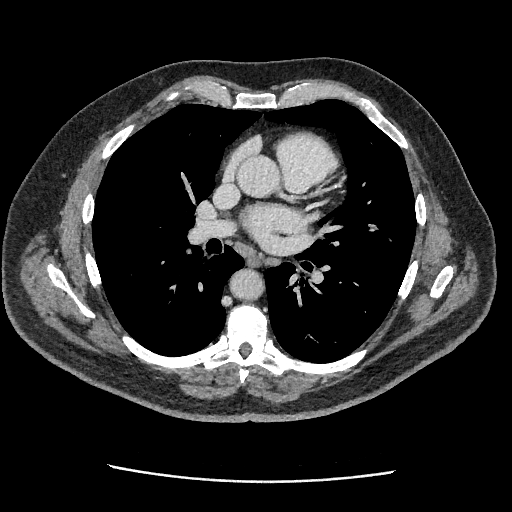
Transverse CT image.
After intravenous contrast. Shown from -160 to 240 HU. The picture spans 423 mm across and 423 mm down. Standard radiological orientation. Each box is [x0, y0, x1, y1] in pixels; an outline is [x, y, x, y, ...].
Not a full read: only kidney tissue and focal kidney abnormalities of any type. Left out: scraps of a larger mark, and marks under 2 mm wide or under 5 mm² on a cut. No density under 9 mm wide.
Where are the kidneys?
This slice is about 14 cm above the level of the kidneys and shows no kidney.
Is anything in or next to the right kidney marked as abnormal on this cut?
No.
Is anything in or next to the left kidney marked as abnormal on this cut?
No.